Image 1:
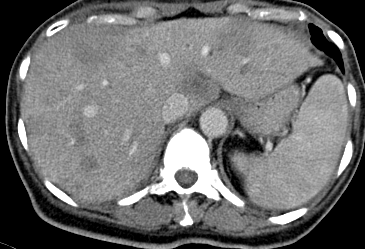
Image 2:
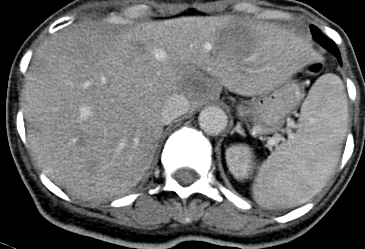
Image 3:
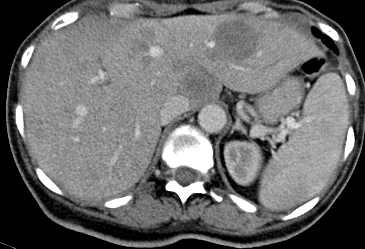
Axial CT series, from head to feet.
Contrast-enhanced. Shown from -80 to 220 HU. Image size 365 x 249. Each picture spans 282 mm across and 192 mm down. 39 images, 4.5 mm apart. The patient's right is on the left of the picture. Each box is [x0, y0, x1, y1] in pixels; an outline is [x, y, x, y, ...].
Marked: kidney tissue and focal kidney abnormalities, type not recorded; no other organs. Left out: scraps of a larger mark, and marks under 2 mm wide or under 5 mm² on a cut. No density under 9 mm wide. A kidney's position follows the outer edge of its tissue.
Left kidney: first seen on image 1. Image 3: left kidney [221, 138, 264, 187]. Images 1 to 3: no focal lesion recorded.
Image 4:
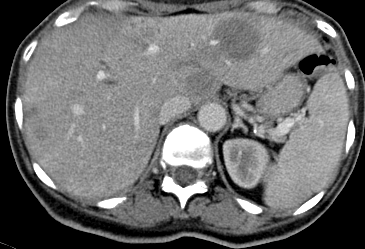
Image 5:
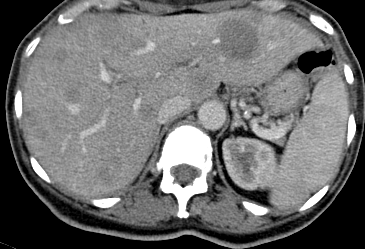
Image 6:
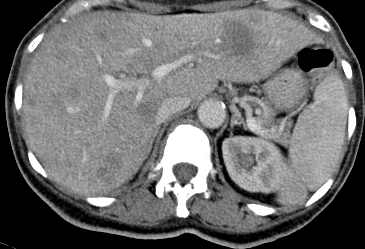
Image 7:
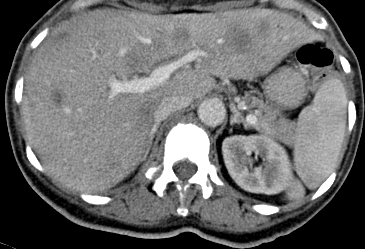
Image 5: left kidney [221, 137, 277, 191]. Images 4 to 7: no focal lesion recorded.
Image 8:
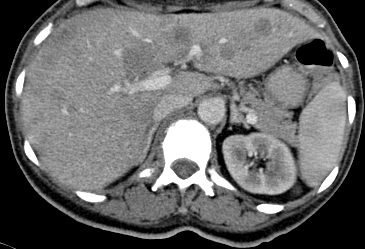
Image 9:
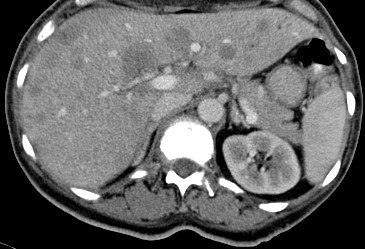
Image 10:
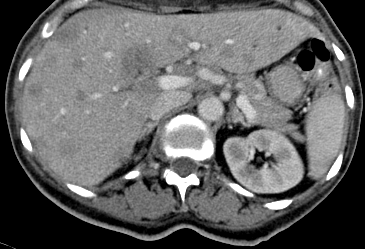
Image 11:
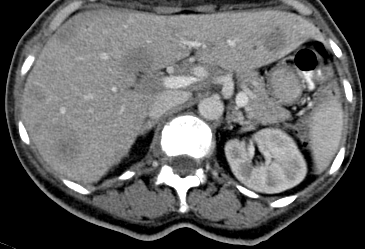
Image 11: left kidney [223, 126, 308, 194].
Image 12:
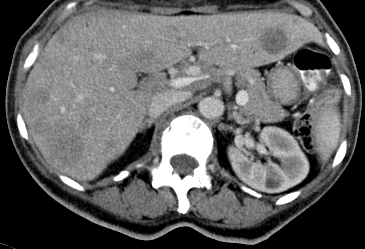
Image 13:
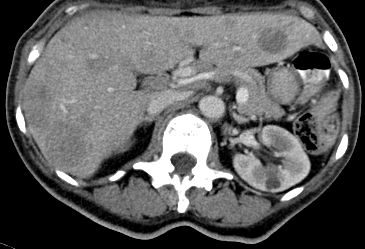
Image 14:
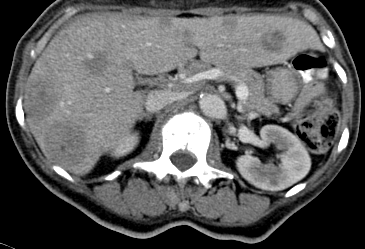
Right kidney: first seen on image 14. On image 12, left kidney [226, 125, 310, 195]. Focal lesion of the left kidney, posterior interpolar region, 12 x 12 mm, seen from image 12 to 14; on image 13 it is at [264, 175, 282, 191]; about 15 HU inside, close to water in density, darker than the nearby kidney tissue (about 90 HU).
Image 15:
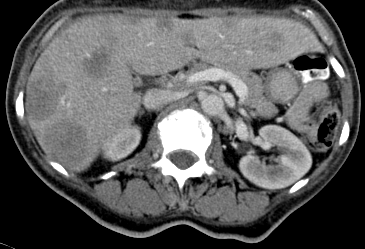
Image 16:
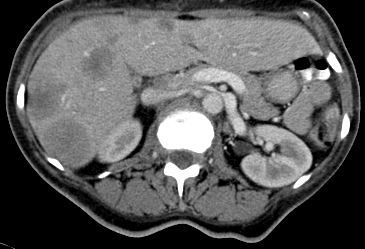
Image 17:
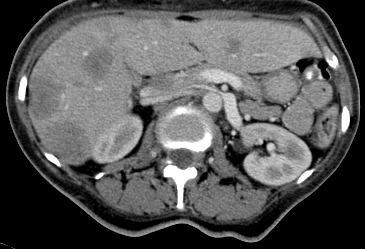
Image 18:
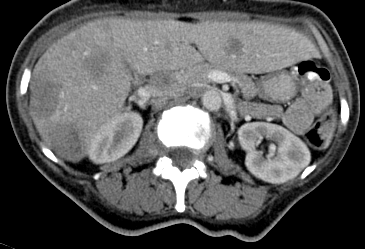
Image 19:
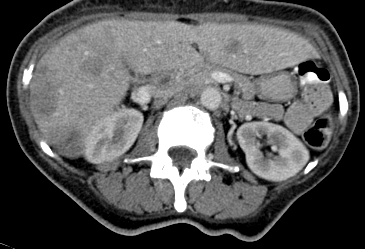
Image 17: right kidney [91, 114, 144, 165] and left kidney [240, 121, 313, 186].
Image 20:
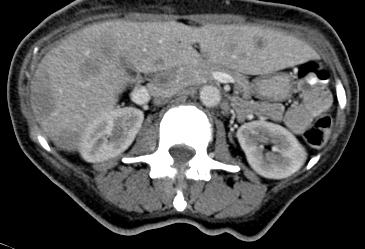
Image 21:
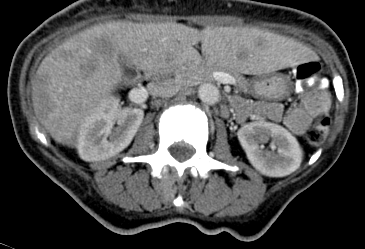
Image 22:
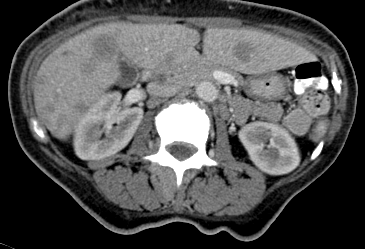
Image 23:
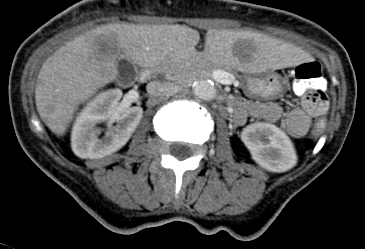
Image 20: right kidney [79, 106, 145, 164] and left kidney [236, 119, 307, 181]. No focal lesion is marked on images 20 to 23.
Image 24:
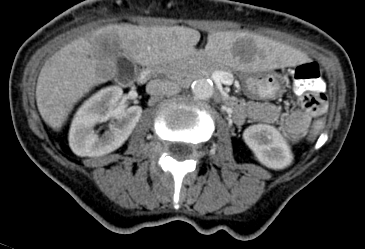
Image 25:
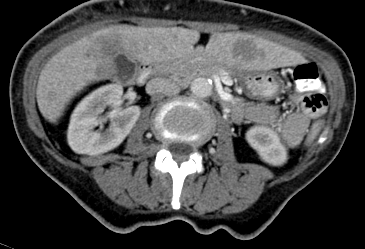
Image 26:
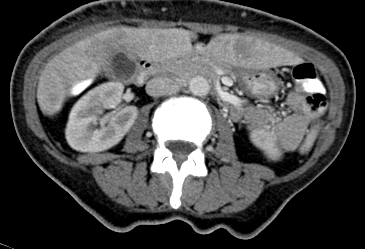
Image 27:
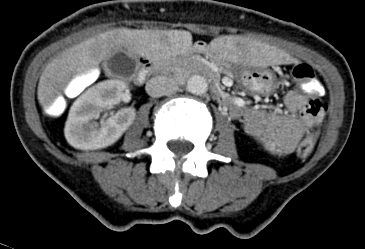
On image 24, right kidney [67, 84, 143, 158] and left kidney [241, 124, 294, 170]. Images 24 to 27: no focal lesion recorded. The left kidney ends on image 26.
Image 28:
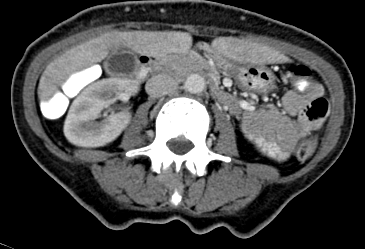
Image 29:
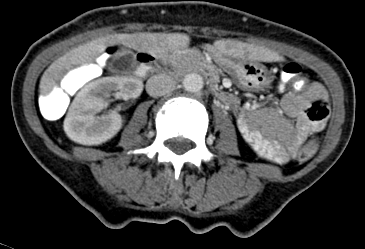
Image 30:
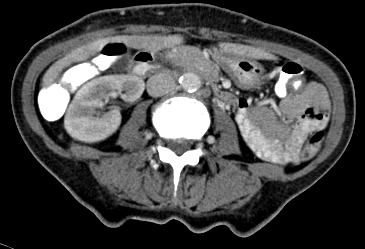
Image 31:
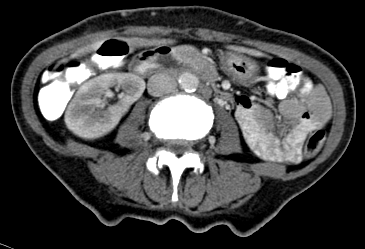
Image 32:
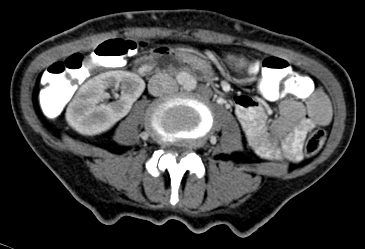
On image 29, right kidney [62, 75, 144, 147]. No focal lesion is marked on images 28 to 32.
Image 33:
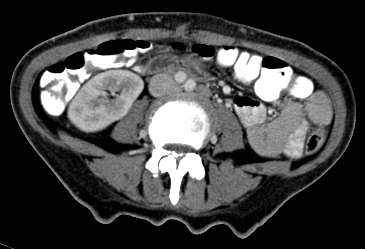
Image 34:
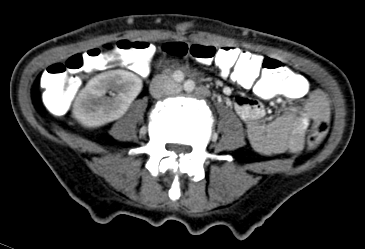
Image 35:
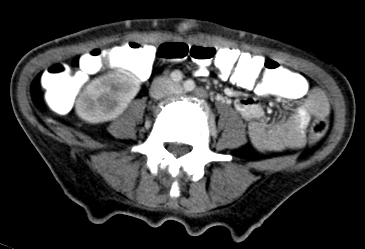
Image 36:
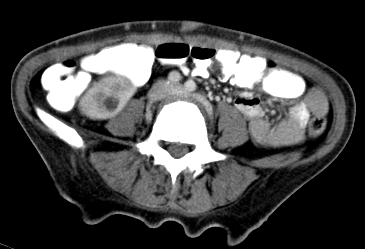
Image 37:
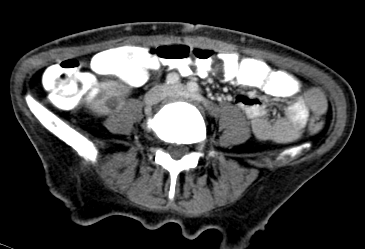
On image 35, right kidney [75, 71, 141, 125]. Focal lesion of the right kidney, lower pole, 10 x 10 mm, on images 36 to 37, widest on image 36 at [104, 96, 119, 111]; attenuation near 10 HU, close to water in density. The right kidney ends on image 37.
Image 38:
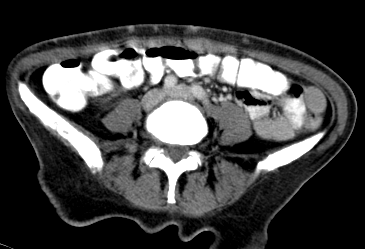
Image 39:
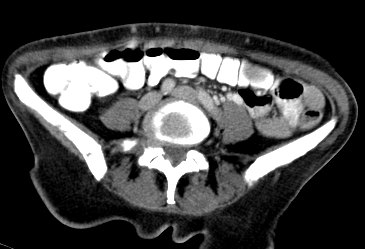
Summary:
Right kidney: about 12 cm long, about 150 mL of kidney tissue, one marked focal lesion seen on these images.
Left kidney: about 12 cm long, about 150 mL of kidney tissue, one marked focal lesion.